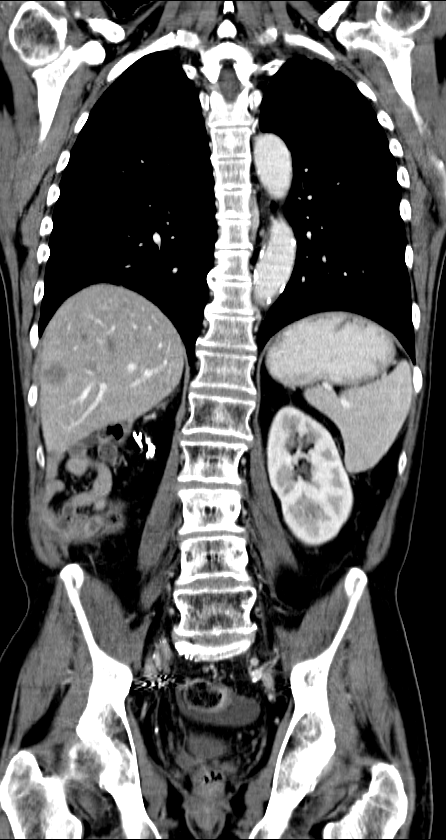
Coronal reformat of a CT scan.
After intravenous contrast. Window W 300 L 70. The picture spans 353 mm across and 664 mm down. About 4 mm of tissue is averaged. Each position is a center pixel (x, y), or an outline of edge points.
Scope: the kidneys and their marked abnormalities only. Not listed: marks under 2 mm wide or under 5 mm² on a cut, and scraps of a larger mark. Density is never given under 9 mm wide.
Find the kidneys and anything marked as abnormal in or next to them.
The right renal fossa holds no kidney. Left kidney tissue: outline (288, 405) (297, 408) (306, 415) (318, 421) (328, 430) (336, 444) (338, 452) (341, 456) (342, 464) (350, 480) (353, 496) (353, 504) (350, 516) (338, 532) (336, 537) (320, 545) (308, 545) (304, 543) (297, 538) (290, 530) (284, 519) (283, 507) (281, 502) (275, 490) (272, 487) (270, 481) (267, 464) (267, 444) (270, 429) (272, 422) (280, 409).
The left kidney shows no marked abnormality here.